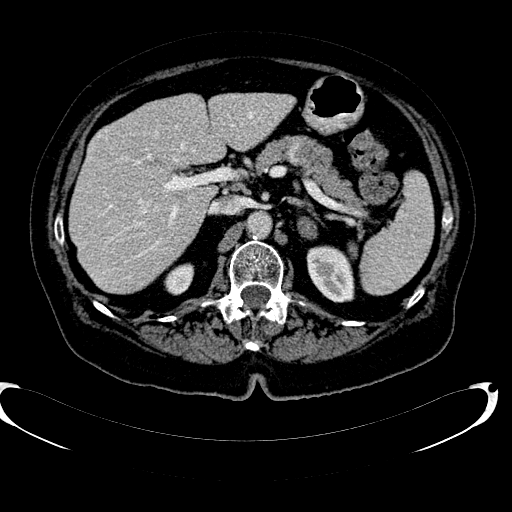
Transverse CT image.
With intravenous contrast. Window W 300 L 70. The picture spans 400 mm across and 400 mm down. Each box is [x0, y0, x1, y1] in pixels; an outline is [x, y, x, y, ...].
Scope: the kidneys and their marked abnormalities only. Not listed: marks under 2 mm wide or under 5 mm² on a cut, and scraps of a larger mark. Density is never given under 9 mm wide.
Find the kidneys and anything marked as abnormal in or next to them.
Right kidney tissue: outline [187, 265, 191, 265, 193, 269, 192, 280, 191, 283, 189, 284, 188, 288, 186, 291, 184, 291, 182, 293, 172, 293, 170, 292, 168, 288, 166, 287, 165, 283, 166, 278, 168, 277, 168, 275, 172, 271, 176, 270, 178, 268, 181, 268, 182, 266], at the level of its upper third. Left kidney tissue: outline [319, 247, 333, 248, 334, 250, 339, 251, 346, 257, 349, 269, 351, 270, 353, 283, 353, 297, 351, 300, 343, 301, 342, 303, 329, 300, 320, 292, 320, 290, 312, 282, 310, 274, 308, 273, 307, 256, 308, 252, 313, 250, 314, 248], cut through its upper third.